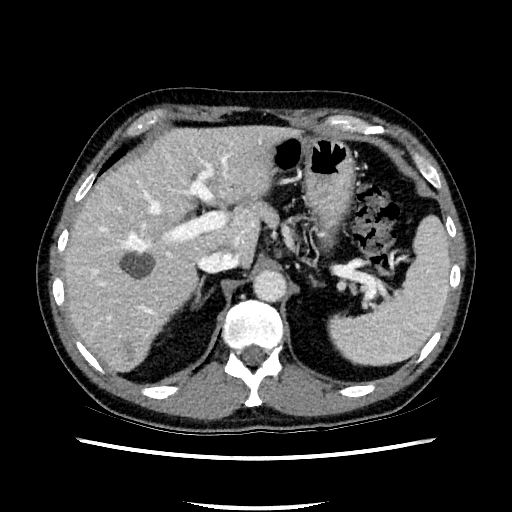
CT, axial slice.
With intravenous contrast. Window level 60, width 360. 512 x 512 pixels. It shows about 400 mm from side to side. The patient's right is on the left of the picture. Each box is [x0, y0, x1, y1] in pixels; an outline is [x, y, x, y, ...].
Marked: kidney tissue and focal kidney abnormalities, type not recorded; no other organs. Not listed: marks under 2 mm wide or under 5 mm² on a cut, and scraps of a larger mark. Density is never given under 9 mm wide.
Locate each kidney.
No kidney is on this slice, which lies less than 3 cm above the level of the kidneys.
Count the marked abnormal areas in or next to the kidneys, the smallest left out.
None.